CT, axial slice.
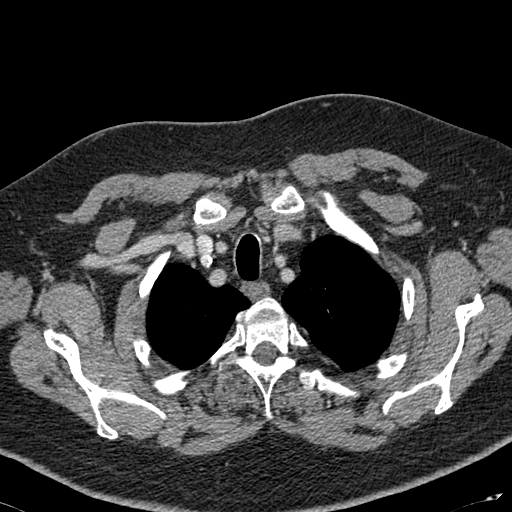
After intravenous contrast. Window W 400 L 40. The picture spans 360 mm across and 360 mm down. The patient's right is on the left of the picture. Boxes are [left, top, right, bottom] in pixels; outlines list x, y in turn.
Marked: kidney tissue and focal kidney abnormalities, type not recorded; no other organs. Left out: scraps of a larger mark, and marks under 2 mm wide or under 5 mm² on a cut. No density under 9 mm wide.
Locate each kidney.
No kidney is on this slice, which lies about 24 cm above the level of the kidneys.
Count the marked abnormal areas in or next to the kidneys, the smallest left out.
None.